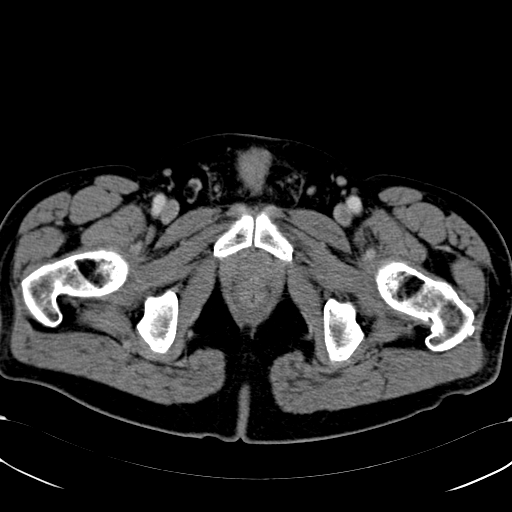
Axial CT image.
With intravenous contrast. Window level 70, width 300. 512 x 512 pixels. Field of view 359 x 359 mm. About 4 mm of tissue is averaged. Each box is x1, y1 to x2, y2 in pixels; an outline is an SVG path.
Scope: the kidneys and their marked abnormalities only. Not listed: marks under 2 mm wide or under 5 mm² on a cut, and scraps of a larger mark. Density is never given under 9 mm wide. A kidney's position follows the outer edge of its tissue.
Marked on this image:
No kidney is on this slice, which lies about 18 cm below the level of the kidneys.